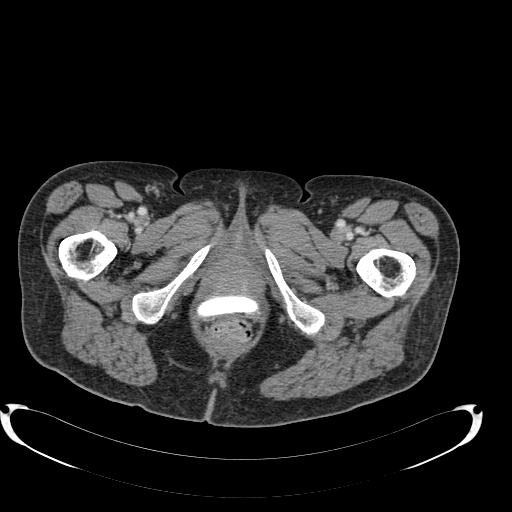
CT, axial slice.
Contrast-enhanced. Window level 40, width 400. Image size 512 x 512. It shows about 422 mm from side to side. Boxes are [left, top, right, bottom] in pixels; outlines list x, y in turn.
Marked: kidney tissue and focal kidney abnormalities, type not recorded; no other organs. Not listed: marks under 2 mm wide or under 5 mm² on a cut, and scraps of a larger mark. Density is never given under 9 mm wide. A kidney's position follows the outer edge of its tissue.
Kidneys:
The slice lies below the level of the kidneys, by about 23 cm; no kidney tissue is cut.